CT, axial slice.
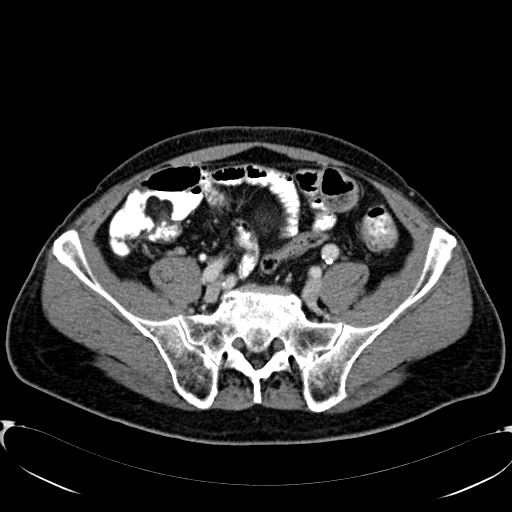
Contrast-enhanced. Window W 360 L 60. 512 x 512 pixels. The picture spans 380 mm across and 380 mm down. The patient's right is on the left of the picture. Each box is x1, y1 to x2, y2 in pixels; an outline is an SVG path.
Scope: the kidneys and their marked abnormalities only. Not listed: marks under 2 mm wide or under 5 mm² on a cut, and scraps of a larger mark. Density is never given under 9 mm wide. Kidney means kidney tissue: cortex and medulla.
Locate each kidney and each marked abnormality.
The slice lies below the level of the kidney, by about 9 cm; no kidney tissue is cut.